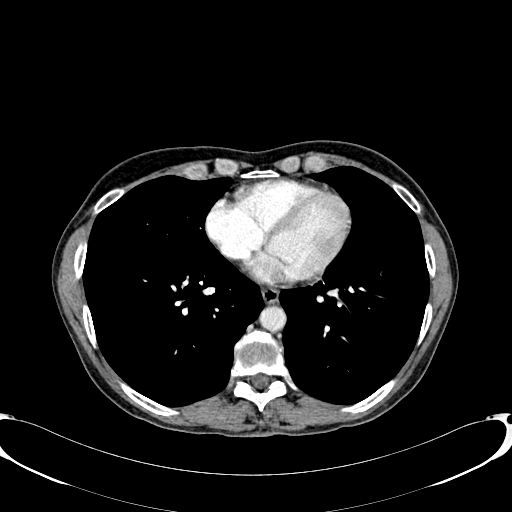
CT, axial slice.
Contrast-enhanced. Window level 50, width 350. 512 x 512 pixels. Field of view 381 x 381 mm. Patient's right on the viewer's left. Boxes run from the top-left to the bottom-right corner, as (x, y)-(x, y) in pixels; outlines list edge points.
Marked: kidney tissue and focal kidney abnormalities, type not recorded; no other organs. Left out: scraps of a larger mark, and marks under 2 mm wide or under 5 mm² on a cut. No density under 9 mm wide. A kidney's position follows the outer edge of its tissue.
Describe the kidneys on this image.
The slice lies above the level of the kidneys, by roughly 9 cm; no kidney tissue is cut.